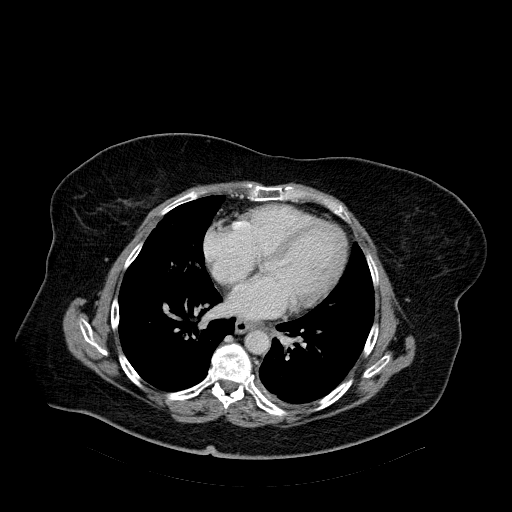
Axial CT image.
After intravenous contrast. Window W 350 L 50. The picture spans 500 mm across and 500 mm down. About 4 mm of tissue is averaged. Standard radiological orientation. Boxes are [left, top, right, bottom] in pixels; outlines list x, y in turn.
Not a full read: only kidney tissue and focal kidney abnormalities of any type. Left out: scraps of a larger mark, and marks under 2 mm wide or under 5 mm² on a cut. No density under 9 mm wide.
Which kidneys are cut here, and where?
No kidney is on this slice, which lies roughly 11 cm above the level of the kidneys.
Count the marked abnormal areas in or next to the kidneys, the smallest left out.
None.